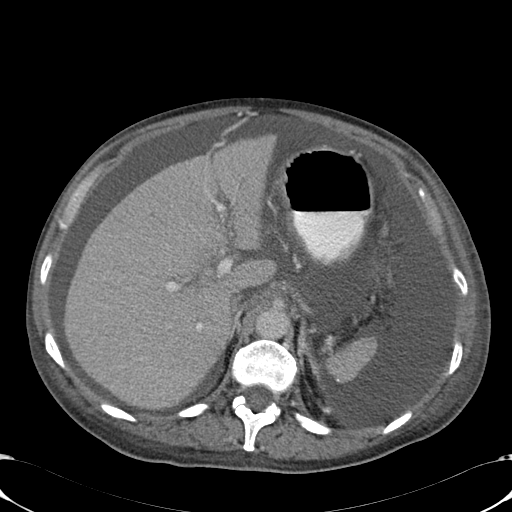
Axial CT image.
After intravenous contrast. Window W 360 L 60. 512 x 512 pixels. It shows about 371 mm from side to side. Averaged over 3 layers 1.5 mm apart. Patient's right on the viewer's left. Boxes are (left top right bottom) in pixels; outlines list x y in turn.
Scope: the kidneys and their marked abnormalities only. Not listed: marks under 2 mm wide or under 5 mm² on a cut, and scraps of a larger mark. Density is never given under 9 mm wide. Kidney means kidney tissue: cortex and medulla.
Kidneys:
This slice is less than 3 cm above the level of the kidneys and shows no kidney.